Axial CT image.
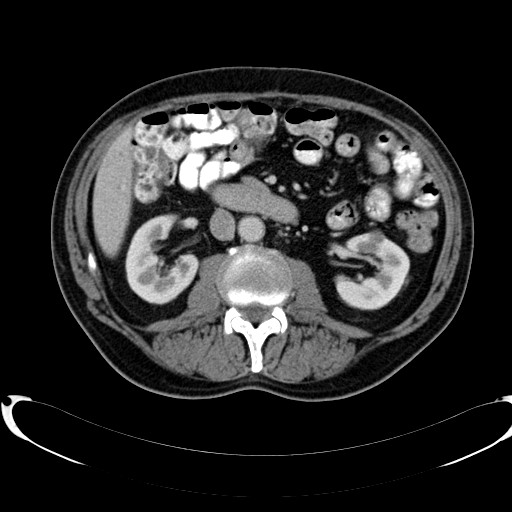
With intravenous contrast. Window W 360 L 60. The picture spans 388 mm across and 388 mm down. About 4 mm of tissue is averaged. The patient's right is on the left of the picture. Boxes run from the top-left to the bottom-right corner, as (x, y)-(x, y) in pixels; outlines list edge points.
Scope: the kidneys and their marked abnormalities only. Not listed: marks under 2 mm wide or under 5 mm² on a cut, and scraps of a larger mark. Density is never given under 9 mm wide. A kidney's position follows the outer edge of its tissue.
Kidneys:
Right kidney tissue: (125, 213)-(200, 306), cut through its middle third. Left kidney tissue: outline (369, 233) (370, 239) (376, 244) (381, 243) (385, 236) (393, 243) (399, 245) (402, 250) (406, 253) (406, 255) (409, 257) (410, 263) (410, 268) (408, 274) (406, 275) (404, 284) (402, 285) (396, 297) (391, 302) (381, 307) (380, 309) (373, 310) (359, 309) (358, 307) (346, 304) (340, 298) (336, 291) (335, 283) (336, 278) (340, 276) (346, 277) (348, 278) (348, 280) (354, 281) (357, 284) (361, 284) (368, 278) (375, 276) (377, 272) (377, 267) (381, 263) (380, 258) (378, 256) (373, 255) (372, 253) (360, 253) (356, 251) (350, 251) (347, 249) (348, 240) (355, 236); the slice crosses its middle third.
- The left kidney has a focal abnormality of 11 by 11 mm, anterior part, at (369, 229)-(385, 245); mean about 55 HU, lower than the kidney tissue beside it (about 130 HU).
No focal abnormality is marked in the right kidney on this image.